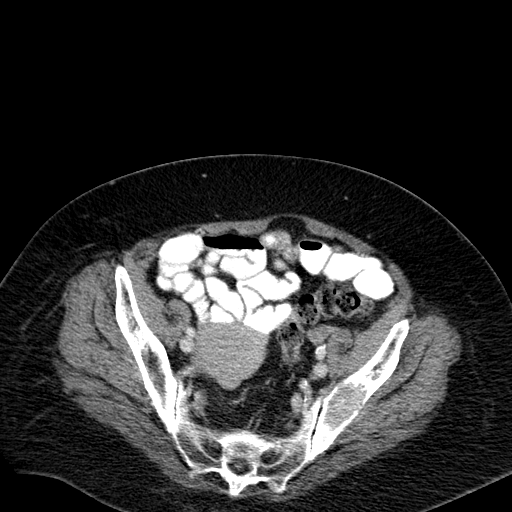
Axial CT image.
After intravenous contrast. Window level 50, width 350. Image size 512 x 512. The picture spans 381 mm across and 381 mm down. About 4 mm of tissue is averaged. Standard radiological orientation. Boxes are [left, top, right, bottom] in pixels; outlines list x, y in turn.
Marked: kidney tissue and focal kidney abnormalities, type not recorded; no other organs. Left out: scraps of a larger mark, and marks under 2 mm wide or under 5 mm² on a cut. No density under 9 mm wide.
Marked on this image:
The slice lies below the level of the kidneys, by roughly 10 cm; no kidney tissue is cut.